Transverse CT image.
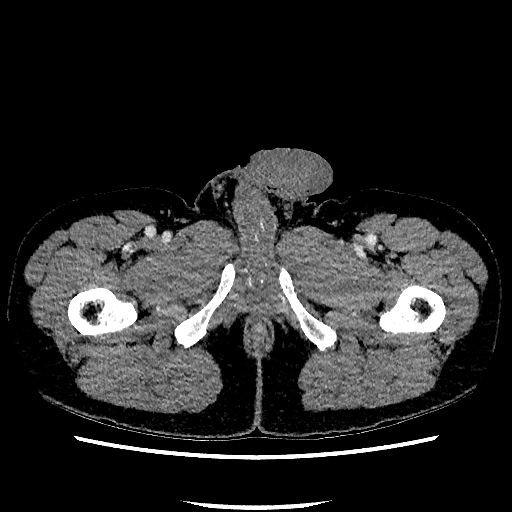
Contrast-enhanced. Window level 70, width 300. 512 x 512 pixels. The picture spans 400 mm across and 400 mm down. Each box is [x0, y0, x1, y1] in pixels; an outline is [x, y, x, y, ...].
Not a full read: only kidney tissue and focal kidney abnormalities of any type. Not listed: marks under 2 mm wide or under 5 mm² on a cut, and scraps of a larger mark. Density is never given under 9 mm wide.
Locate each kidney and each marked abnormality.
This slice is about 26 cm below the level of the kidneys and shows no kidney.